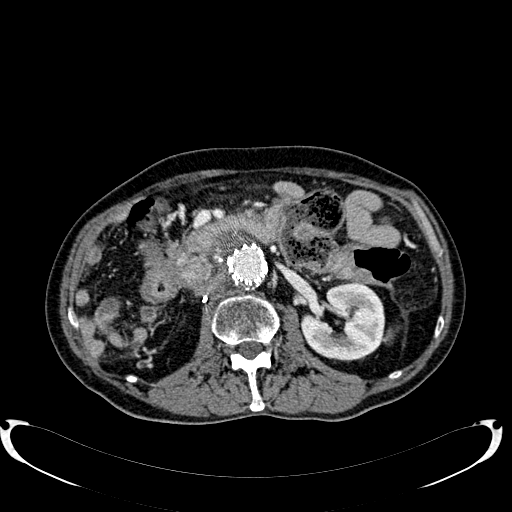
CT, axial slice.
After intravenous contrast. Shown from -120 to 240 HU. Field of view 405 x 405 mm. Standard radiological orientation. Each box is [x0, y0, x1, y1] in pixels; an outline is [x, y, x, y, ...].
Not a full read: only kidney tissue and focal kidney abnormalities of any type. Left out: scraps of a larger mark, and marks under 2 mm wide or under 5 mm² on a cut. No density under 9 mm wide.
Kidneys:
The right kidney is absent. Left kidney tissue: outline [351, 283, 362, 283, 365, 286, 369, 287, 382, 302, 384, 314, 384, 331, 381, 344, 372, 354, 362, 359, 341, 360, 324, 357, 323, 355, 317, 353, 308, 345, 302, 331, 303, 316, 312, 315, 317, 319, 325, 322, 331, 327, 333, 335, 337, 338, 342, 338, 345, 335, 346, 322, 352, 319, 355, 312, 359, 309, 356, 306, 351, 306, 350, 311, 345, 310, 344, 308, 333, 308, 334, 307, 327, 300, 327, 292, 331, 288], cut through its mid portion.
Lesion of the left kidney, at [349, 305, 360, 318]; seen only at its margin on this cut.